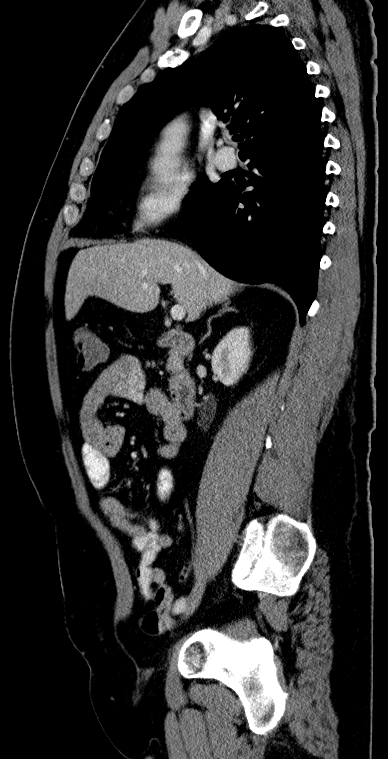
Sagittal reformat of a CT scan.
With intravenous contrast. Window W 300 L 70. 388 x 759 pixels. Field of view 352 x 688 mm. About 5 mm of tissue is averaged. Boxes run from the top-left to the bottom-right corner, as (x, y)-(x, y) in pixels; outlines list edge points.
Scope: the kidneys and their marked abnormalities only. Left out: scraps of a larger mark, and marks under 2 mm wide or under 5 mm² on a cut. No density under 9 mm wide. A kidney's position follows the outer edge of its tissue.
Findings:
Right kidney tissue: outline (239, 327) (249, 328) (250, 341) (255, 351) (251, 356) (248, 368) (233, 385) (226, 386) (219, 380) (215, 373) (210, 363) (211, 355) (214, 349) (229, 331).
The right kidney shows no marked focal lesion here.